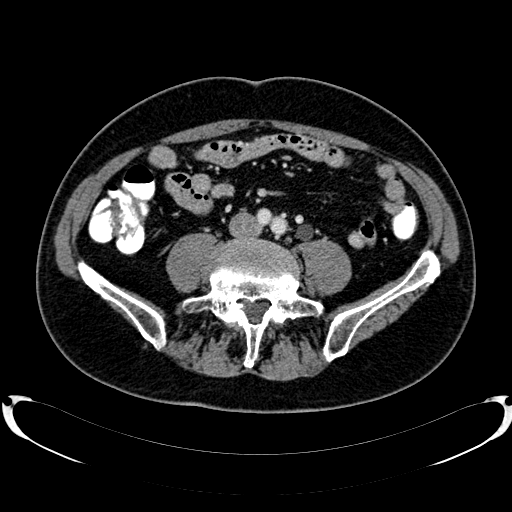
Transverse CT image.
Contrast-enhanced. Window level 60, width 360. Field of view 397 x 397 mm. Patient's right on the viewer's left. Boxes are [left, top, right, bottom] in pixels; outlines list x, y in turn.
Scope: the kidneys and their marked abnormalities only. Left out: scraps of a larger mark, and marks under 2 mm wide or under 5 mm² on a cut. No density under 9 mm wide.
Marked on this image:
No kidney is on this slice, which lies less than 3 cm below the level of the kidneys.